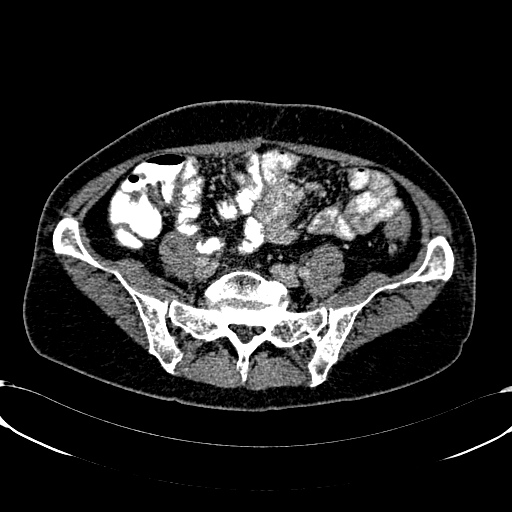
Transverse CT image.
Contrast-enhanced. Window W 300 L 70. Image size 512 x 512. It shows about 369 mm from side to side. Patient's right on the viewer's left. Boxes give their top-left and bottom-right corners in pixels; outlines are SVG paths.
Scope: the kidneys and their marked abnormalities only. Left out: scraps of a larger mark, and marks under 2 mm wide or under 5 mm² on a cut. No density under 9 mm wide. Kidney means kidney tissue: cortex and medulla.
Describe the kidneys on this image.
The slice lies below the level of the kidneys, by about 6 cm; no kidney tissue is cut.